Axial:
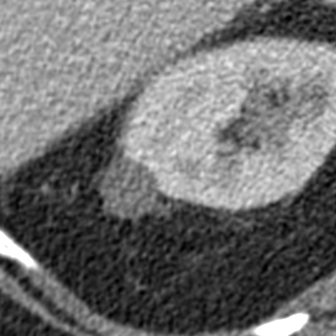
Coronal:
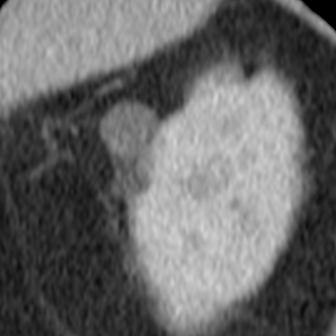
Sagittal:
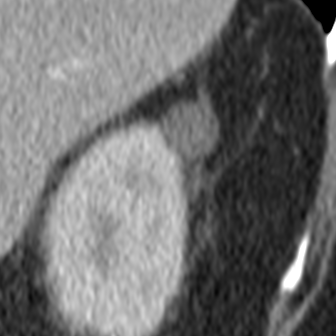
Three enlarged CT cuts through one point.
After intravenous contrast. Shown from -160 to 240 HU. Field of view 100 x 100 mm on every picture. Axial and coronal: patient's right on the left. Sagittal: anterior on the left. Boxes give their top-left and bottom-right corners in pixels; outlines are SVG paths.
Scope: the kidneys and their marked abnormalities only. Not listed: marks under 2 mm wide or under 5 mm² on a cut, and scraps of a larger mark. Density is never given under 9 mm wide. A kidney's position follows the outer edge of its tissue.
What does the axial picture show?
Right kidney tissue: outline M254 39H290L295 44H316L320 47H330L335 50V142L328 156L324 158L318 171L297 192L278 197L274 202H265L257 207H237L234 211L232 207H215L202 202H178L156 184L139 159L126 156V146L124 144L129 117L133 115L139 97L146 93V88L151 87L154 80L159 75L164 74L166 70L184 64L186 60L194 57L214 54L219 49L234 47L239 44H249Z; the slice crosses its upper pole.
[{"finding": "lesion", "kidney": "right", "site": "posterolateral part", "size": "18 by 15 mm", "density": "mean about 30 HU, lower than the kidney tissue beside it (about 130 HU)", "location": "x1=104 y1=155 x2=161 y2=214"}]
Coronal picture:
Right kidney tissue: outline M212 74H217L220 77H229L245 87H250L264 78H270L276 83L278 90L291 105L299 126V153L296 157V161L300 169L302 186L295 205L292 222L288 228L287 238L274 258L270 270L256 287L209 322H178L166 308L161 294L156 291L153 283L148 280L146 272L137 258V249L132 233V217L137 196L146 187L148 155L161 137L164 127L190 100L196 85Z.
[{"finding": "lesion", "kidney": "right", "site": "lateral upper pole", "size": "18 by 16 mm", "location": "x1=100 y1=102 x2=162 y2=156"}]
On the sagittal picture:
Right kidney tissue: outline M130 125L156 126L157 131L165 141V146L172 149L181 162L187 214L184 273L162 323L151 334L147 335H81L76 331L68 329L60 319L54 306V298L50 293L47 282V256L44 245L47 215L58 189L80 156L98 140Z.
[{"finding": "lesion", "kidney": "right", "site": "posterior upper pole", "size": "18 by 16 mm", "location": "x1=156 y1=102 x2=218 y2=156"}]
Axial x1=104 y1=155 x2=161 y2=214, coronal x1=100 y1=102 x2=162 y2=156 and sagittal x1=156 y1=102 x2=218 y2=156 show the same lesion: right kidney, posterolateral upper pole, transverse 17 mm, AP 17 mm, craniocaudal 15 mm.